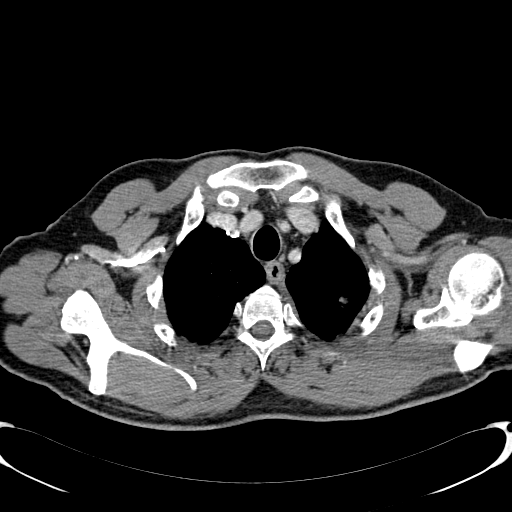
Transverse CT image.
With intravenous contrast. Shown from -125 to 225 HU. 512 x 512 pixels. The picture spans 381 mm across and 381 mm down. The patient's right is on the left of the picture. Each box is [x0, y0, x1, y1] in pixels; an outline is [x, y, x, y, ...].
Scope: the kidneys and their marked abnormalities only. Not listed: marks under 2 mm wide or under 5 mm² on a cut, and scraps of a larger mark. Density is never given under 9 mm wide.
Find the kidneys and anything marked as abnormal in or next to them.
This slice is about 25 cm above the level of the kidneys and shows no kidney.